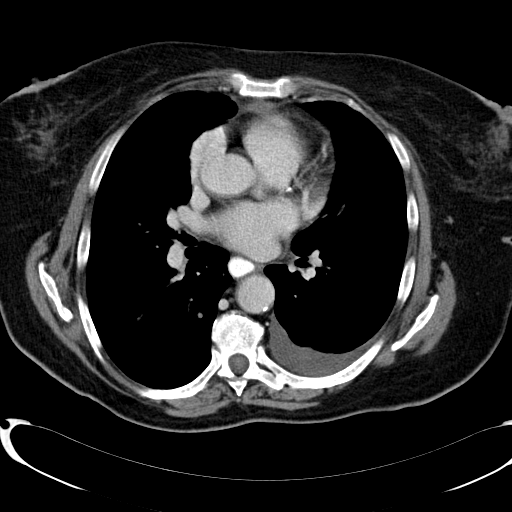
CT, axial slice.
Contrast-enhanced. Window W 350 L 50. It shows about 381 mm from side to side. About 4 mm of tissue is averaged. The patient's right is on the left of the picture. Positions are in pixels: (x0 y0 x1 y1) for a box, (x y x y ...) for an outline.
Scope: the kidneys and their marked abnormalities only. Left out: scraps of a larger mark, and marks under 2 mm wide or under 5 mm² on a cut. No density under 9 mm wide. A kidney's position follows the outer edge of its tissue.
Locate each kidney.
The slice lies above the level of the kidneys, by roughly 12 cm; no kidney tissue is cut.
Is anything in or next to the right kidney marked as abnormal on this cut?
No.
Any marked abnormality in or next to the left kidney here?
No.